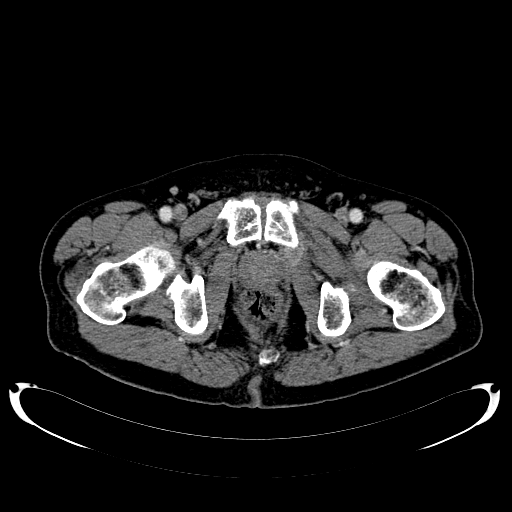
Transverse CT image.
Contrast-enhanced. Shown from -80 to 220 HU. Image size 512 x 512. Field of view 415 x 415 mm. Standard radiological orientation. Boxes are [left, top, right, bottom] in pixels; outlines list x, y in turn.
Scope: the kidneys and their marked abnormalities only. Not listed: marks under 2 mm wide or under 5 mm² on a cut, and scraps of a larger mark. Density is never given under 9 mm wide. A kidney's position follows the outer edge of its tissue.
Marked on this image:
This slice is roughly 21 cm below the level of the kidneys and shows no kidney.